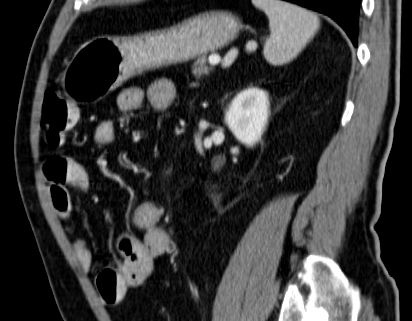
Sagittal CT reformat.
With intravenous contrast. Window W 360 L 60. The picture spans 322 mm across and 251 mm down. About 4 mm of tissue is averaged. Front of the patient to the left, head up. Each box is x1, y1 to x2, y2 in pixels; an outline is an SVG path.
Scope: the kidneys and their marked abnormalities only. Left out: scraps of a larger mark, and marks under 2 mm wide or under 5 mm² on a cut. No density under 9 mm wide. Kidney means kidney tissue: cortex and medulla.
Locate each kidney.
Left kidney tissue: outline M247 87H259L266 91L269 97V117L266 130L263 133L259 142L253 146H247L239 142L227 127L225 122V114L227 108L232 100L239 92Z.
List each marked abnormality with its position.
None to list on this cut.